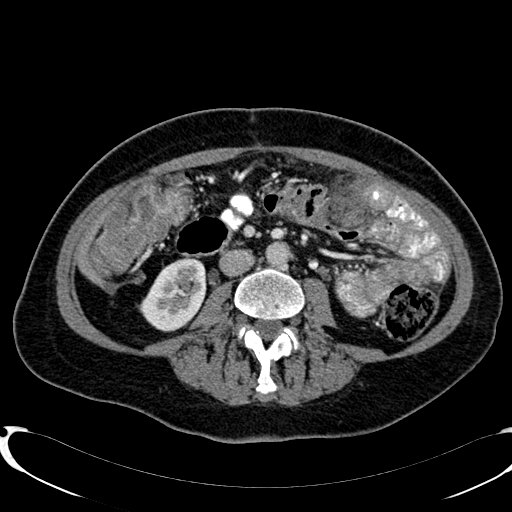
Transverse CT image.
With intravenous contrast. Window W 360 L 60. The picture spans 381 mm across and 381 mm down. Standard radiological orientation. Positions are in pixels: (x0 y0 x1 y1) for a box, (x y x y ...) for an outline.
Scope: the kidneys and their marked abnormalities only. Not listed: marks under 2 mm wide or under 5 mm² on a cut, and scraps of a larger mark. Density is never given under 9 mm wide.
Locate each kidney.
Right kidney tissue: outline (181 259 196 259 202 262 204 267 205 266 206 296 204 297 204 300 198 312 187 324 177 329 176 331 161 331 160 329 153 327 148 321 146 321 144 314 141 310 142 301 151 291 151 288 161 271 165 267 171 265 173 262 176 262); the slice crosses its lower pole. The left kidney is not seen on this cut.
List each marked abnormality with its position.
No focal abnormality is marked in the right kidney on this image.